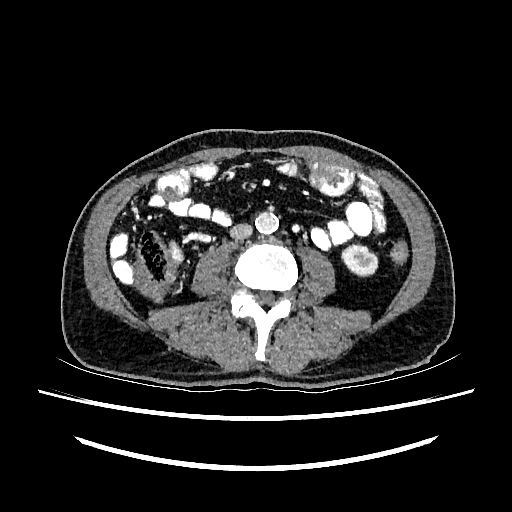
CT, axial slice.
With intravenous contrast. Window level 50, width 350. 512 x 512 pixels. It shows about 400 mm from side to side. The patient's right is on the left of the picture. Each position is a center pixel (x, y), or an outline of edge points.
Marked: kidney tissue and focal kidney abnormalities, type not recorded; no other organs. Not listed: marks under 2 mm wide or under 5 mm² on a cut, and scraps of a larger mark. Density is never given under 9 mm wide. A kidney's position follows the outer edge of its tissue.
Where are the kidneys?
The right kidney is not seen on this cut. Left kidney tissue: outline (353, 244) (365, 245) (375, 252) (379, 258) (379, 267) (374, 275) (368, 277) (358, 277) (350, 271) (342, 262) (340, 258) (340, 253) (344, 248), cut through its lower pole.
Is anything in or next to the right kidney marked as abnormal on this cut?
No.
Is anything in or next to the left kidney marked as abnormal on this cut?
No. No lesion is recorded in the left kidney on this cut.